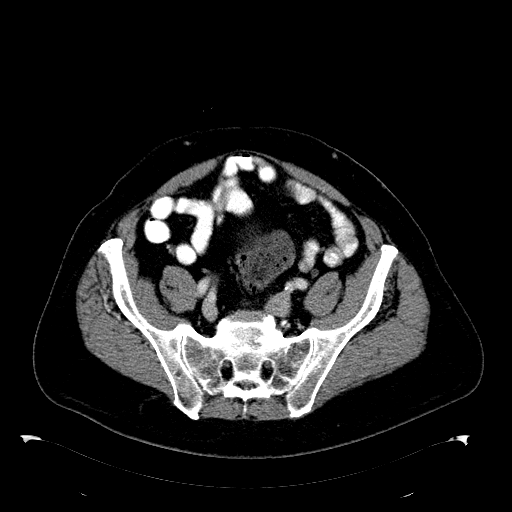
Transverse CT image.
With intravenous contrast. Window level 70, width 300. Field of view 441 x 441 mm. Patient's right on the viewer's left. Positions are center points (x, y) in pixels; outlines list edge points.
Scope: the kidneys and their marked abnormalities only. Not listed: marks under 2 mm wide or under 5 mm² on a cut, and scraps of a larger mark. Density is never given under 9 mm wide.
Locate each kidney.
This slice is about 10 cm below the level of the kidneys and shows no kidney.
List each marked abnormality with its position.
None.